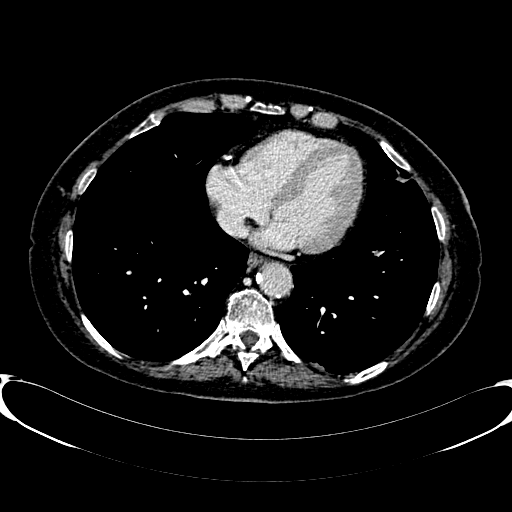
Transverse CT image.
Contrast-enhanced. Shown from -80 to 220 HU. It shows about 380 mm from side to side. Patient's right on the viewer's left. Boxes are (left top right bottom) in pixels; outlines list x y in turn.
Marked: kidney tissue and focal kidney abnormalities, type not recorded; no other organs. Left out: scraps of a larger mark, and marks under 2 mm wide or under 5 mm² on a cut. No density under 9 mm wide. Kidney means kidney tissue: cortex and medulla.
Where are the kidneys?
The slice lies above the level of the kidney, by about 11 cm; no kidney tissue is cut.
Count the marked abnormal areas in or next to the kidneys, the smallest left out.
None.